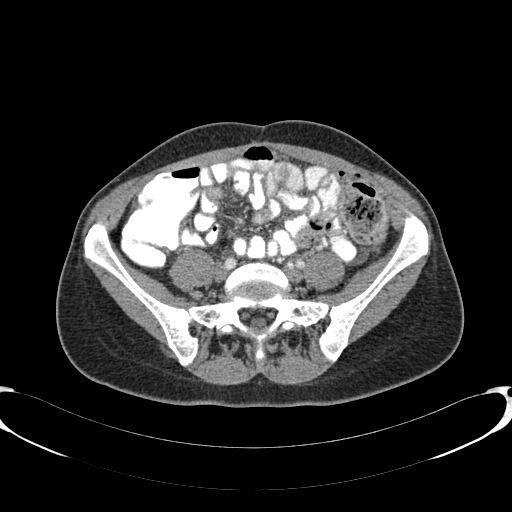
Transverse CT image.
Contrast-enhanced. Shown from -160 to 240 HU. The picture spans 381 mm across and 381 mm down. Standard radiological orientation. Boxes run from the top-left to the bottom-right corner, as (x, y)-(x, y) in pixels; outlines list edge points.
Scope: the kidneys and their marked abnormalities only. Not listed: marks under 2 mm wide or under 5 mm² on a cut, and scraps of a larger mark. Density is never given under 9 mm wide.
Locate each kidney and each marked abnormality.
The slice lies below the level of the kidneys, by about 4 cm; no kidney tissue is cut.